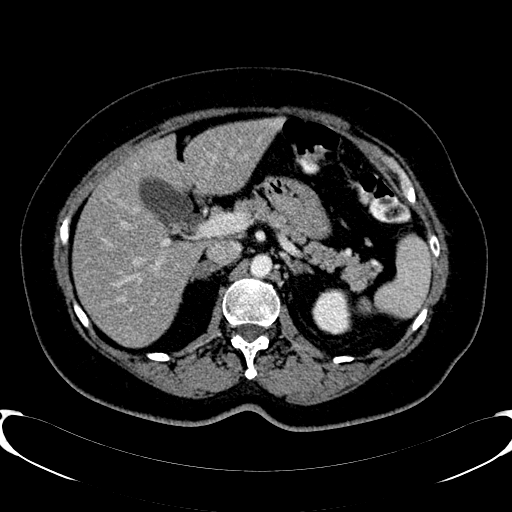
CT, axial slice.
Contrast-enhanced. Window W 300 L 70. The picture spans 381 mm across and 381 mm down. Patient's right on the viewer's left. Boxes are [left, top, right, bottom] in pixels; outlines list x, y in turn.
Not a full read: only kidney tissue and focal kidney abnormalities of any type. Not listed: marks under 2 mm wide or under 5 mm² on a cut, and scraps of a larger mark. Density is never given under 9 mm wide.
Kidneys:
The right kidney is not seen on this cut. Left kidney tissue: [311, 288, 351, 335]; the slice crosses its upper pole.
The left kidney shows no marked focal abnormality here.